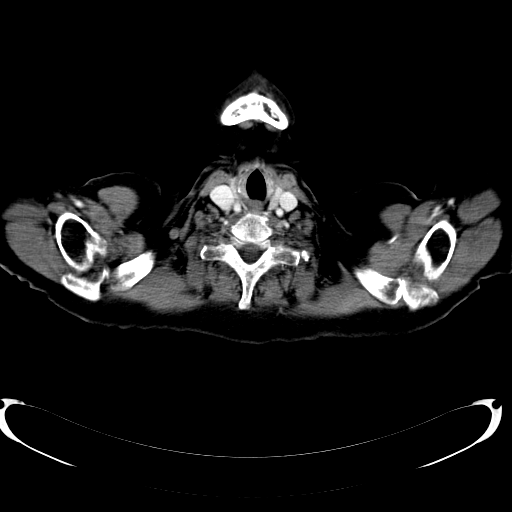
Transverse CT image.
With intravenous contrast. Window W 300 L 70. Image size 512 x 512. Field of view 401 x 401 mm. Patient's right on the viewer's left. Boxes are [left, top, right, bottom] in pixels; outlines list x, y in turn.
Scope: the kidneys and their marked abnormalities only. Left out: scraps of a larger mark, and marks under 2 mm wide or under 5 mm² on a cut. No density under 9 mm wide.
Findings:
This slice is roughly 24 cm above the level of the kidneys and shows no kidney.